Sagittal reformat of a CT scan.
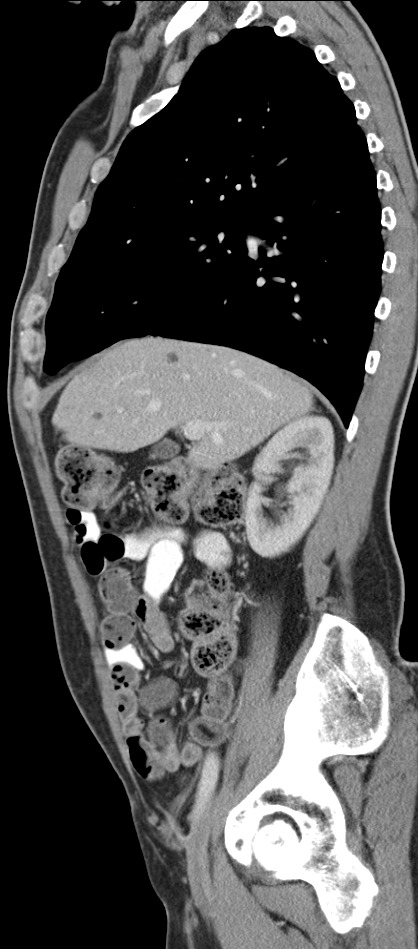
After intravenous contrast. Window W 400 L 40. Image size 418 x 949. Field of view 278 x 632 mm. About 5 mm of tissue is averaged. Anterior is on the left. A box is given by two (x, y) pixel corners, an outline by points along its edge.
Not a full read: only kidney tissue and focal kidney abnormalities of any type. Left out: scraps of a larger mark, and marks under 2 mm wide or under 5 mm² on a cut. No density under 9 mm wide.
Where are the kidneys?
Right kidney tissue: outline (310, 416) (319, 416) (328, 420) (331, 424) (334, 433) (334, 465) (328, 489) (323, 497) (321, 505) (316, 515) (304, 535) (284, 553) (273, 558) (262, 557) (252, 549) (248, 541) (244, 516) (245, 504) (251, 488) (253, 484) (258, 481) (254, 473) (255, 461) (260, 451) (276, 432) (293, 421).
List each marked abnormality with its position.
No abnormality is recorded in the right kidney on this cut.